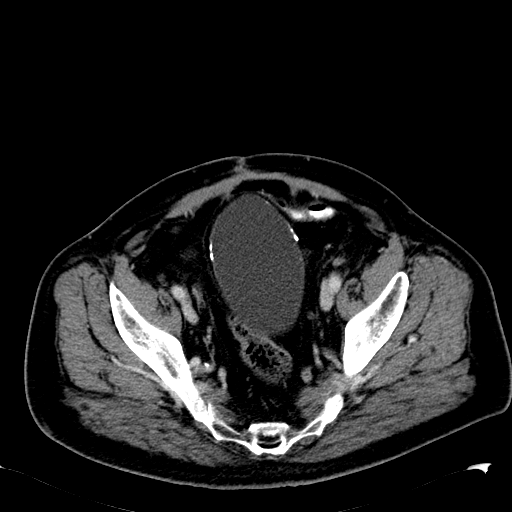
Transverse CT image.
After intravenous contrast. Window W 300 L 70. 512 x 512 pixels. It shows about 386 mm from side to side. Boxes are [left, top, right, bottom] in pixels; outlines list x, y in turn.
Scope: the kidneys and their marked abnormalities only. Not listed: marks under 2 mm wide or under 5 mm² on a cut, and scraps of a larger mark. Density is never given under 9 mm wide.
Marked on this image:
No kidney is on this slice, which lies roughly 9 cm below the level of the kidney.